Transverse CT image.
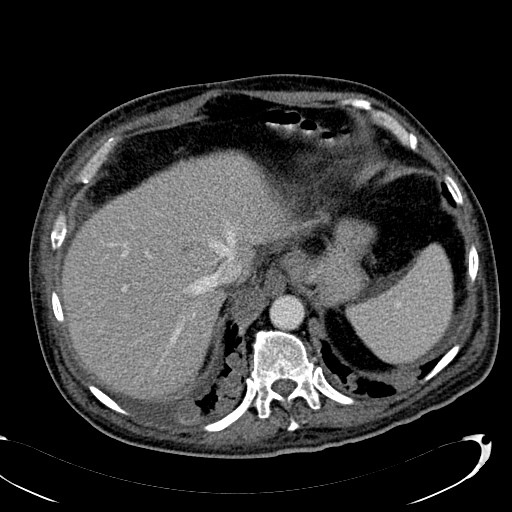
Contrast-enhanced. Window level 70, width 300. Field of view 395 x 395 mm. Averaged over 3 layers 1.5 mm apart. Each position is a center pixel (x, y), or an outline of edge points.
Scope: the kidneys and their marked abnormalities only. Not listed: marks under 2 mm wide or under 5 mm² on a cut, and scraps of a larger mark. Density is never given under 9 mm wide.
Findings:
The slice lies above the level of the kidneys, by less than 3 cm; no kidney tissue is cut.